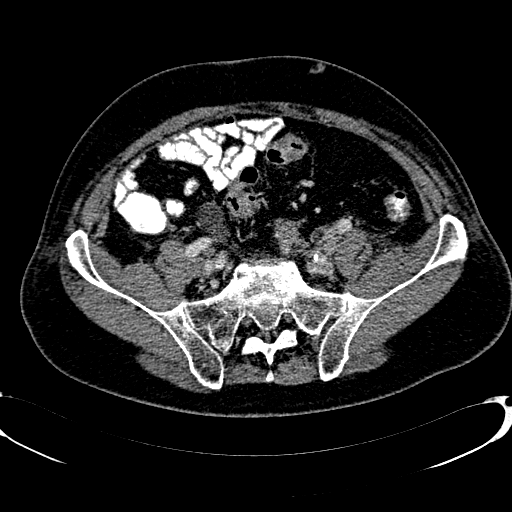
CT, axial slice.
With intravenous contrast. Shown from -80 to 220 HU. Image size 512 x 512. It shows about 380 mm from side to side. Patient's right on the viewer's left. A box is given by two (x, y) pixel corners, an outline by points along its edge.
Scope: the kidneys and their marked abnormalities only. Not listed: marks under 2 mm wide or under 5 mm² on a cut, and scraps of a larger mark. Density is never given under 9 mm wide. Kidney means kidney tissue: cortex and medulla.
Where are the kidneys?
This slice is roughly 7 cm below the level of the kidneys and shows no kidney.
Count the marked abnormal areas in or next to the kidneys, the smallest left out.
None.